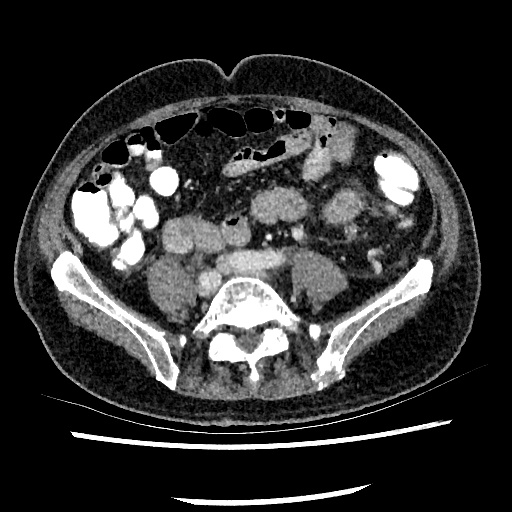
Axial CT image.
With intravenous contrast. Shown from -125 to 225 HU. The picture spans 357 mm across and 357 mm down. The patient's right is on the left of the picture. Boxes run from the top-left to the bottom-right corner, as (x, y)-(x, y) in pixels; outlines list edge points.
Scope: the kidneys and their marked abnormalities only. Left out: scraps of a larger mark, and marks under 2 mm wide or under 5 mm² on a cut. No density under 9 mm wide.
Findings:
No right kidney on this image. On the left, this cut meets only the abnormality; it joins the kidney tissue on other slices.
- 2.6 x 2.0 cm abnormality of the left kidney, at (324, 189)-(362, 223); average density 80 HU.